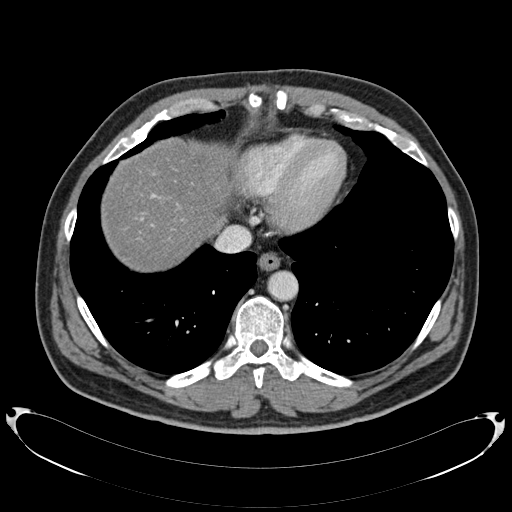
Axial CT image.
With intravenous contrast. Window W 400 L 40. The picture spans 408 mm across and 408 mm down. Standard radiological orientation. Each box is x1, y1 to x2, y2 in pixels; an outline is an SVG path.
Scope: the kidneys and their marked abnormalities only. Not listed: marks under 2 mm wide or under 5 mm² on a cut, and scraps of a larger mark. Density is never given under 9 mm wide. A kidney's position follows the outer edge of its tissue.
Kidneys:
No kidney is on this slice, which lies about 9 cm above the level of the kidneys.